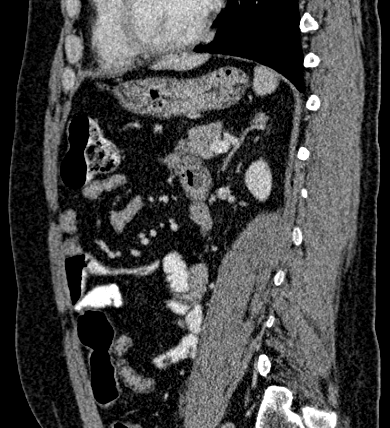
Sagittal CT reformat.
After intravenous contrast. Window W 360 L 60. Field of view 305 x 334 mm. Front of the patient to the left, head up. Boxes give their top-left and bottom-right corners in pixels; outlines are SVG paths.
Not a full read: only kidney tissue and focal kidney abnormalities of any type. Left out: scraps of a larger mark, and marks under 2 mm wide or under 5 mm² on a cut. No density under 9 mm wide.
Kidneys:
Left kidney tissue: x1=243 y1=158 x2=274 y2=203.
No focal abnormality is recorded in the left kidney on this cut.